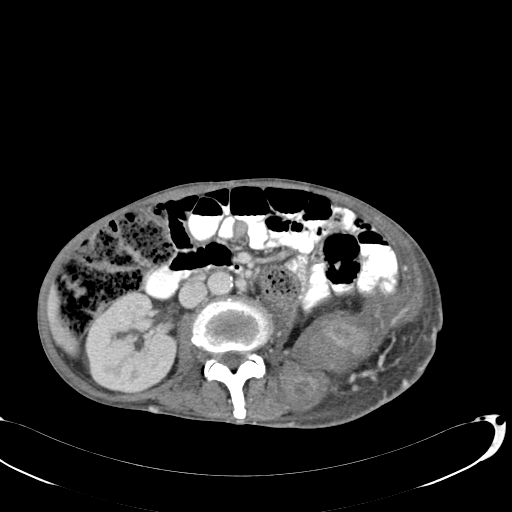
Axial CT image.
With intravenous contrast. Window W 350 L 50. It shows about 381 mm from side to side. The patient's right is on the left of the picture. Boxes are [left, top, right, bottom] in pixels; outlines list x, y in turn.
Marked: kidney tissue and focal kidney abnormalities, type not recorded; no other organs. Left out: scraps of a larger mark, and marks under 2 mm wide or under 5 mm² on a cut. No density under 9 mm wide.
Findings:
Right kidney tissue: [84, 291, 177, 394], at the level of its mid portion. The left renal fossa holds no kidney.
No focal lesion is recorded in the right kidney on this cut.